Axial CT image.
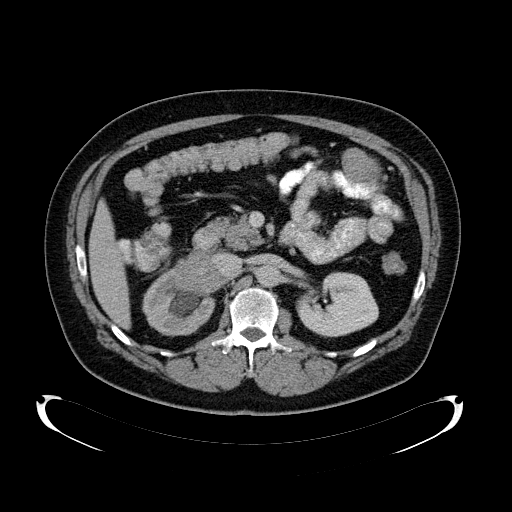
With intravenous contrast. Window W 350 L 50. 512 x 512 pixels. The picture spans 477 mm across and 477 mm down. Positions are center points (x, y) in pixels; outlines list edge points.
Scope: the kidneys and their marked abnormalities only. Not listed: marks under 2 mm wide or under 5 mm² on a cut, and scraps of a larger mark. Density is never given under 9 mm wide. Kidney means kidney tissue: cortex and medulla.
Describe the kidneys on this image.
Right kidney tissue: outline (179, 258) (183, 259) (182, 266) (179, 267) (181, 269) (183, 269) (187, 276) (187, 279) (185, 280) (187, 285) (185, 288) (178, 287) (173, 292) (175, 294) (171, 302) (170, 311) (177, 317) (186, 318) (190, 316) (194, 310) (200, 306) (204, 299) (211, 298) (215, 303) (214, 310) (211, 313) (208, 320) (197, 328) (194, 332) (185, 335) (162, 332) (155, 328) (150, 320) (148, 324) (147, 314) (143, 307) (144, 296) (151, 284) (162, 274) (168, 272) (177, 263), cut through its mid portion. Left kidney tissue: outline (335, 273) (348, 273) (361, 277) (368, 287) (379, 309) (379, 316) (376, 321) (352, 333) (341, 336) (321, 335) (313, 332) (303, 323) (300, 318) (297, 305) (302, 297) (312, 295) (315, 297) (317, 303) (311, 304) (314, 304) (314, 306) (317, 308) (325, 308) (332, 301) (332, 299) (329, 290) (324, 285) (324, 281) (327, 276); the slice crosses its mid portion.
- Abnormality of the right kidney, anteromedial part, 43 x 35 mm, outline (192, 252) (205, 256) (219, 276) (218, 281) (222, 285) (211, 293) (201, 293) (198, 291) (185, 289) (187, 285) (185, 281) (189, 280) (185, 280) (188, 278) (183, 270) (184, 270) (180, 269) (182, 268) (179, 267) (182, 265) (182, 260) (187, 258) (185, 256) (188, 256); attenuation near 70 HU, close to the kidney tissue beside it (about 60 HU).
The left kidney shows no marked abnormality here.